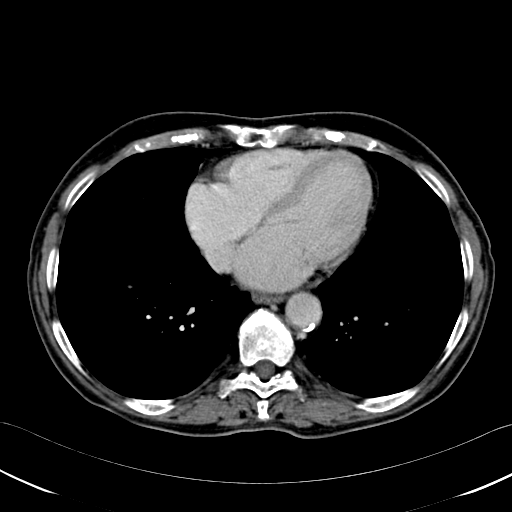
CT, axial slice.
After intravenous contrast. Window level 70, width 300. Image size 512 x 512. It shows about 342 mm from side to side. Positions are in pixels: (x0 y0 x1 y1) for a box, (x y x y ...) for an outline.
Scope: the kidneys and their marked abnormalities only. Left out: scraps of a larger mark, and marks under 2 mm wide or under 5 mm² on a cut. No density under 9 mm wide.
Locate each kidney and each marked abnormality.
The slice lies above the level of the kidneys, by roughly 9 cm; no kidney tissue is cut.